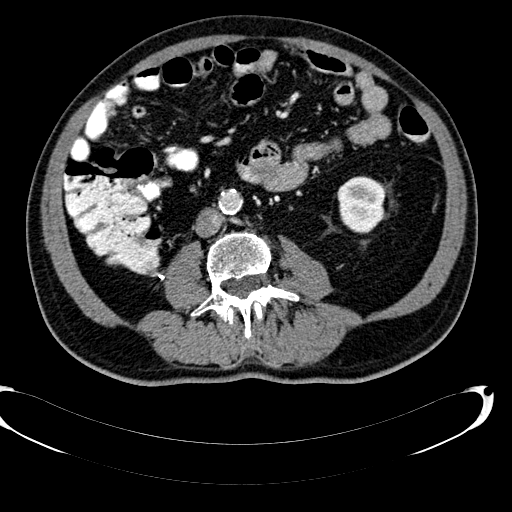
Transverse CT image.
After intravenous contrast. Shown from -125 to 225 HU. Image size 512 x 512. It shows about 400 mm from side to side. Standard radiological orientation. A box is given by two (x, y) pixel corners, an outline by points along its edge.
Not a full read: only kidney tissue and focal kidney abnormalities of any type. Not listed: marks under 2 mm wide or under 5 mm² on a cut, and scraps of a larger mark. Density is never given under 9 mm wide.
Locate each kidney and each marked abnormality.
The right kidney is not seen on this cut. Left kidney tissue: outline (355, 177) (366, 177) (375, 180) (384, 189) (383, 219) (369, 232) (356, 232) (355, 230) (349, 228) (344, 223) (342, 216) (340, 215) (340, 202) (338, 196) (339, 189) (349, 179), cut through its lower third.
No lesion is recorded in the left kidney on this cut.